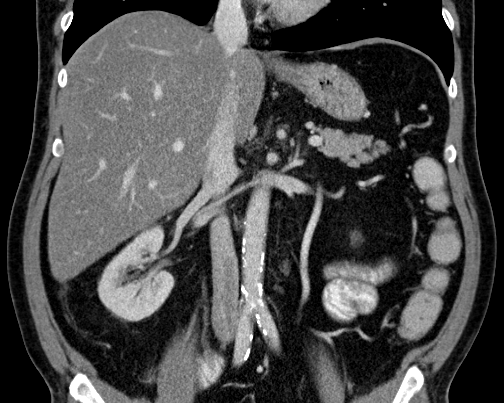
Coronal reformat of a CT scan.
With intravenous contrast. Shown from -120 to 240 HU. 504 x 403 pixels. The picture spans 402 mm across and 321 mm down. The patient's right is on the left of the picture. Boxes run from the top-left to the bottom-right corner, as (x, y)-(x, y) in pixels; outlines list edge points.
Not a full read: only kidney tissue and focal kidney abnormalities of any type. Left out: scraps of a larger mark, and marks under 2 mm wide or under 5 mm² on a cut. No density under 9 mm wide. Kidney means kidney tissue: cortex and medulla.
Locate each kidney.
The right renal parenchyma is at (96, 225)-(176, 324). No left kidney on this image.
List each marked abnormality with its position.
No focal lesion is recorded in the right kidney on this cut.